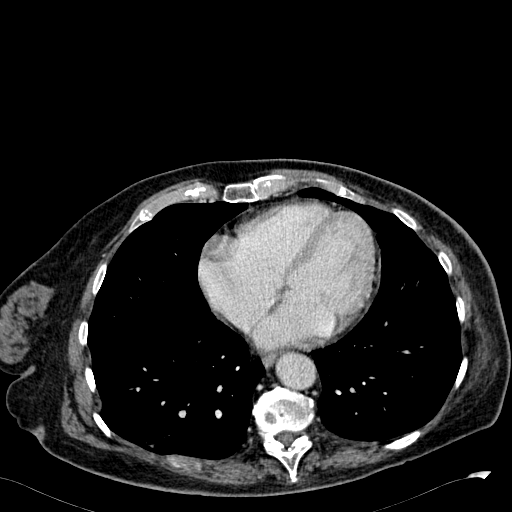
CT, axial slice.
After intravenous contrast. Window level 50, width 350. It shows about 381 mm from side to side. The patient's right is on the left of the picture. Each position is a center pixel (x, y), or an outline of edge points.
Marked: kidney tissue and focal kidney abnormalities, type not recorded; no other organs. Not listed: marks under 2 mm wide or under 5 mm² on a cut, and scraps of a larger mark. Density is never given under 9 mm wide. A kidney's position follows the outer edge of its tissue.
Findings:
No kidney is on this slice, which lies about 5 cm above the level of the kidneys.